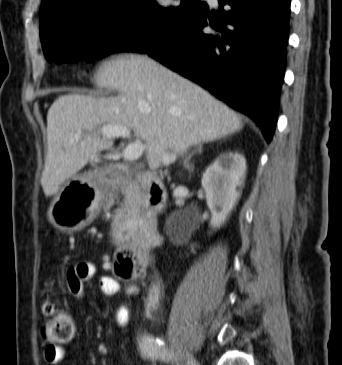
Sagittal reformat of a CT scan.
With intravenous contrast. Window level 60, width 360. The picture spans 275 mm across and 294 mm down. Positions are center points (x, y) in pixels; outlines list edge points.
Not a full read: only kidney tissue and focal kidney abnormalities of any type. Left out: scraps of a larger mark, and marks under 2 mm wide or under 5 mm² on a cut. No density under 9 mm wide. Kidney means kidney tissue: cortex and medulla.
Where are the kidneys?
Right kidney tissue: outline (227, 151) (237, 151) (243, 155) (246, 162) (246, 176) (244, 182) (236, 188) (240, 197) (231, 211) (229, 217) (222, 224) (215, 224) (212, 220) (209, 207) (206, 203) (204, 190) (201, 187) (201, 180) (203, 178) (203, 174) (206, 168) (212, 164) (215, 159) (218, 159) (218, 163) (224, 170) (227, 170) (232, 166) (235, 161) (229, 156).
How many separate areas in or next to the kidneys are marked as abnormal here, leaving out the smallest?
Three.
- The right kidney has a focal abnormality of 8 mm, at center (218, 209).
- Focal abnormality of the right kidney, upper pole, 15 mm, at center (226, 161); about 30 HU inside, lower than the kidney tissue beside it (about 95 HU).
- The right kidney has a focal abnormality of 8 mm, posterior part, at center (239, 188).